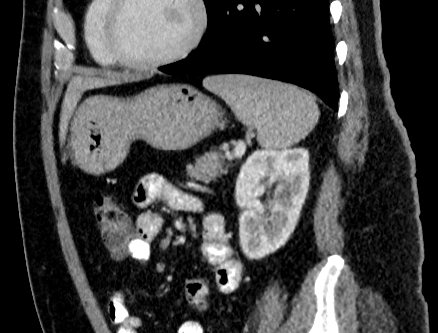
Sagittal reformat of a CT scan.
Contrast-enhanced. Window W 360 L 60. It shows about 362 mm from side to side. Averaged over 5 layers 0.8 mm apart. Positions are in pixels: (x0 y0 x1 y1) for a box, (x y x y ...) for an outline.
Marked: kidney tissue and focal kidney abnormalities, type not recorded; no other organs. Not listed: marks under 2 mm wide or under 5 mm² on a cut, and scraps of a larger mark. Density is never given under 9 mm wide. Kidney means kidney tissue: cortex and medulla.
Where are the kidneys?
The left renal parenchyma is at (234 146 312 262).
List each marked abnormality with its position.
Left renal focal abnormality, at (278 190 291 200); only its edge is cut here.